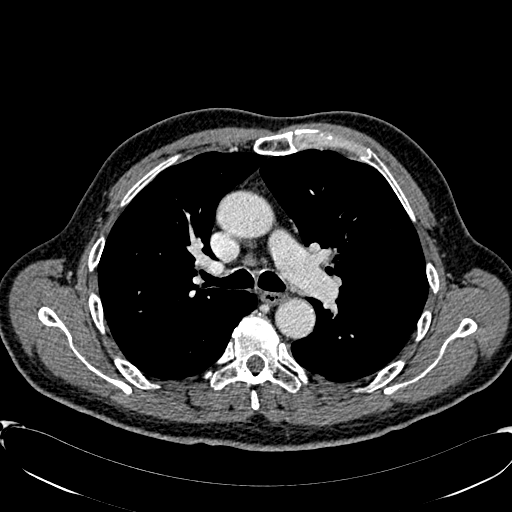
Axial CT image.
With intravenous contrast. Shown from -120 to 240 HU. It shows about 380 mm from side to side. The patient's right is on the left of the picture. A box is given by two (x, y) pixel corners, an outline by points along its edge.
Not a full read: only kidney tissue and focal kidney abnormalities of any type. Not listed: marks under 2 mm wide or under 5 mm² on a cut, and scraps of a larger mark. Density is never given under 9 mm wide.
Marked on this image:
The slice lies above the level of the kidney, by about 16 cm; no kidney tissue is cut.